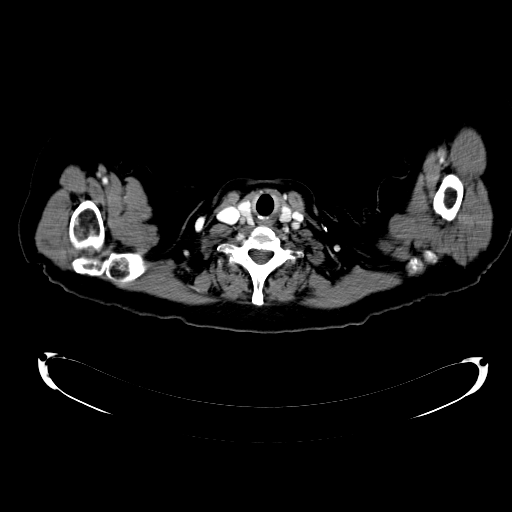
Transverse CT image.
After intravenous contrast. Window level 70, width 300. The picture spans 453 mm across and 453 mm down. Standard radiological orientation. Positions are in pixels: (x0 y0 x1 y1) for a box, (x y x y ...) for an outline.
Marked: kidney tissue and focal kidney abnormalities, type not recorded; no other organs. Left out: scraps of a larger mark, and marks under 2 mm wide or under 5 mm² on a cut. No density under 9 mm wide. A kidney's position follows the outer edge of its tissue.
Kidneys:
The slice lies above the level of the kidneys, by roughly 28 cm; no kidney tissue is cut.